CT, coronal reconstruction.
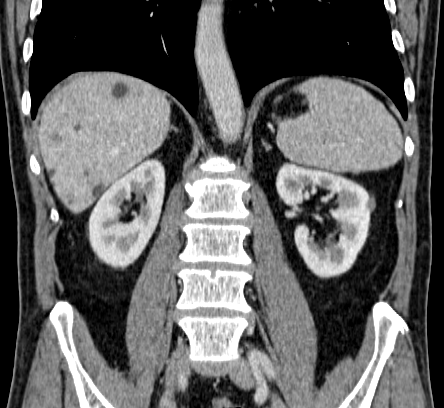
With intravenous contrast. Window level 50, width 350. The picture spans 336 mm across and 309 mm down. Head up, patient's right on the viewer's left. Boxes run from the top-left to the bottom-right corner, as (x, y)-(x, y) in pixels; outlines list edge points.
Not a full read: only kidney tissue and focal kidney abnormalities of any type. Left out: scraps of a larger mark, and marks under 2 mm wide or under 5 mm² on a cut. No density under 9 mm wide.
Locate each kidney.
Right kidney (87, 156)-(167, 269). Left kidney (273, 160)-(373, 281).
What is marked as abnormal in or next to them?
- The left kidney has a focal abnormality of 10 x 8 mm, lateral interpolar region, at (365, 197)-(377, 213).
No focal abnormality is recorded in the right kidney on this cut.